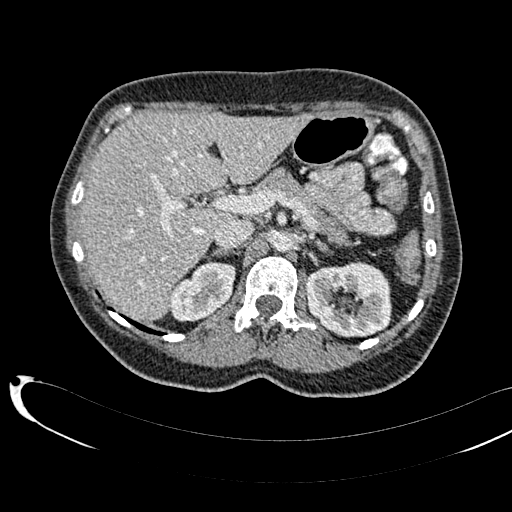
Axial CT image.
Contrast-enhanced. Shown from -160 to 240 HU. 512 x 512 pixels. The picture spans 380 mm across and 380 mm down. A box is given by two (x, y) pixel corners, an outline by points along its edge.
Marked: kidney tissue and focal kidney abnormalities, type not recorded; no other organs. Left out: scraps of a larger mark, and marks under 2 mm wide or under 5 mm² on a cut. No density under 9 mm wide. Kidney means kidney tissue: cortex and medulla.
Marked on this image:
The right renal parenchyma is at (170, 262)-(237, 323); the slice crosses its upper pole. Left kidney tissue: (305, 262)-(392, 339).
No focal abnormality is marked in either kidney on this image.